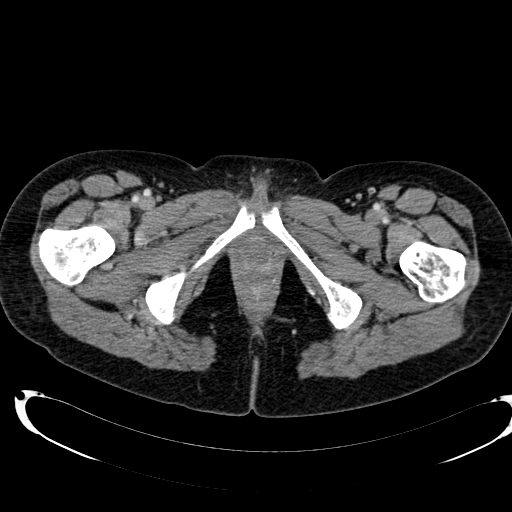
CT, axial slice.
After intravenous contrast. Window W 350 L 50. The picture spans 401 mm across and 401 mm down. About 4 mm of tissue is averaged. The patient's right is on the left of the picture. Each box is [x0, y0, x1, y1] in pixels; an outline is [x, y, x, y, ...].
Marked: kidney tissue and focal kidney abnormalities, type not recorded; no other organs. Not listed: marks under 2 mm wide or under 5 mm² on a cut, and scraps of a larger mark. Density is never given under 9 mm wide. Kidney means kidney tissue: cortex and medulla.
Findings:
No kidney is on this slice, which lies about 18 cm below the level of the kidneys.